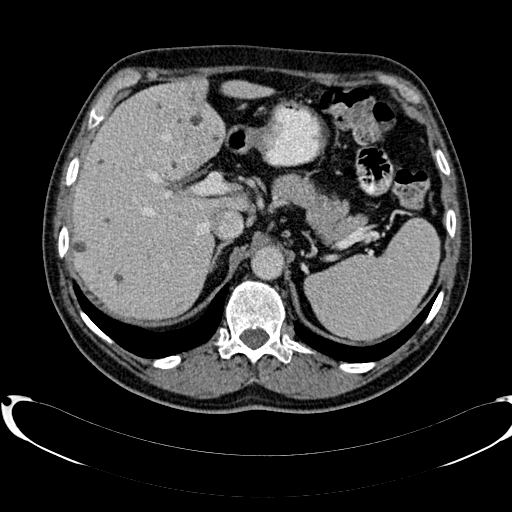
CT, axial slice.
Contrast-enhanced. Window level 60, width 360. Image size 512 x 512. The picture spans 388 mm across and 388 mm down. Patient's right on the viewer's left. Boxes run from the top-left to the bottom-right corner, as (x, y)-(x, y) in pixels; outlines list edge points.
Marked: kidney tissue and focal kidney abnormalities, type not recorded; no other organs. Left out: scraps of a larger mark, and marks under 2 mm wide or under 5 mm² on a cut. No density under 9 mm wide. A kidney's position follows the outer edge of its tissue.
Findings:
The slice lies above the level of the kidneys, by roughly 3 cm; no kidney tissue is cut.